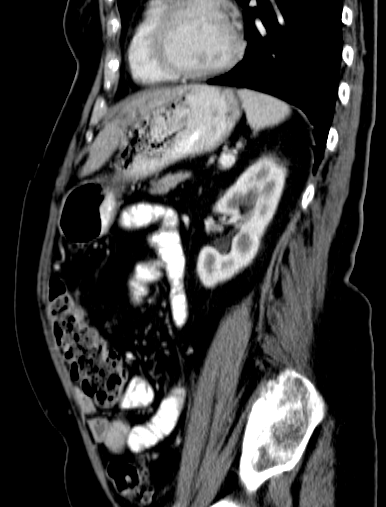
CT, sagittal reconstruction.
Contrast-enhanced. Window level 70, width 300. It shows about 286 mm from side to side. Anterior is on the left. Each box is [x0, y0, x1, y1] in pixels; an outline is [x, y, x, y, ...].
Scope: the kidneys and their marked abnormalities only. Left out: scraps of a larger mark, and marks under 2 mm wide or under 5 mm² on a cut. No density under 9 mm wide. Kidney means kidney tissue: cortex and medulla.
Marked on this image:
Left kidney [195, 154, 288, 289].